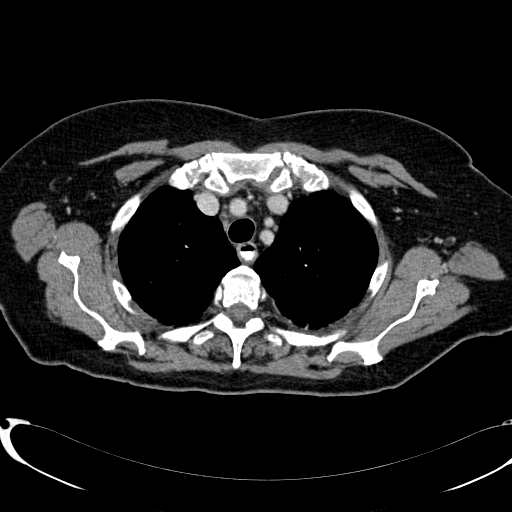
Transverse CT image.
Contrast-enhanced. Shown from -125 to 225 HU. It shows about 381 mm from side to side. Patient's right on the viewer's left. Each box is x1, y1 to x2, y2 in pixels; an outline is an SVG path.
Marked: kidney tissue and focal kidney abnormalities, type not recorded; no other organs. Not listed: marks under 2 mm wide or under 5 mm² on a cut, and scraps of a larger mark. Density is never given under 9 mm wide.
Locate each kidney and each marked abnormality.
No kidney is on this slice, which lies roughly 21 cm above the level of the kidneys.